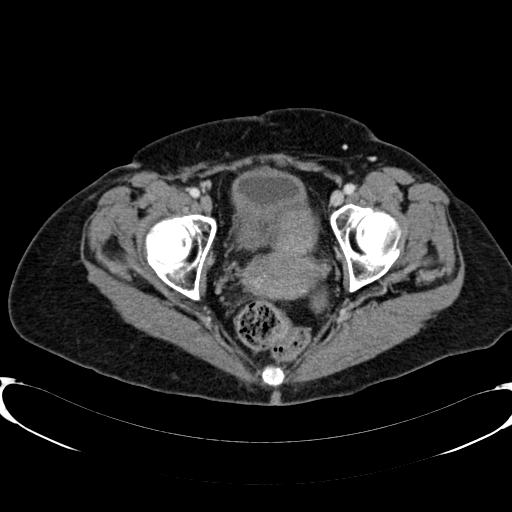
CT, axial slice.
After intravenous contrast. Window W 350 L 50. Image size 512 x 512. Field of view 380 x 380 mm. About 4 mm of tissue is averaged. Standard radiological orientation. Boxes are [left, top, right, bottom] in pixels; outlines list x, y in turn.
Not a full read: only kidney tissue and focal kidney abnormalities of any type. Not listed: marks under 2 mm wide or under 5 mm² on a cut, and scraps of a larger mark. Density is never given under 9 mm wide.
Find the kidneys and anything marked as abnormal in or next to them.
The slice lies below the level of the kidneys, by about 15 cm; no kidney tissue is cut.